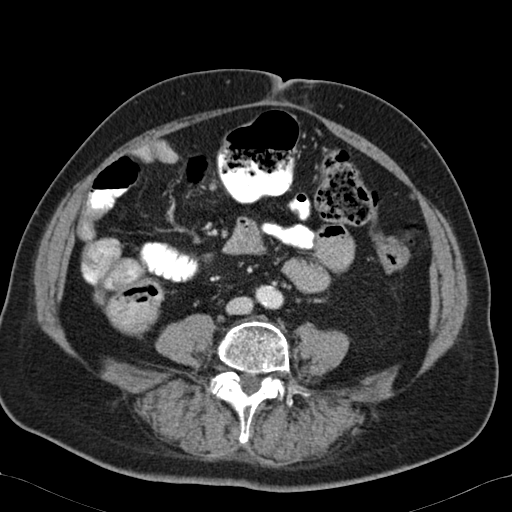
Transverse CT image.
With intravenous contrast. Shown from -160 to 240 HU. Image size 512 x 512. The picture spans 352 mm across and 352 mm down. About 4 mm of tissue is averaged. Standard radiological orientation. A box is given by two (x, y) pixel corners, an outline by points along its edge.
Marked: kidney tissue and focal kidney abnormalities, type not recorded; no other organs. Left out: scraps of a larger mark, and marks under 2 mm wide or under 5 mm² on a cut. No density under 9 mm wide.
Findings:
No kidney is on this slice, which lies less than 3 cm below the level of the kidney.